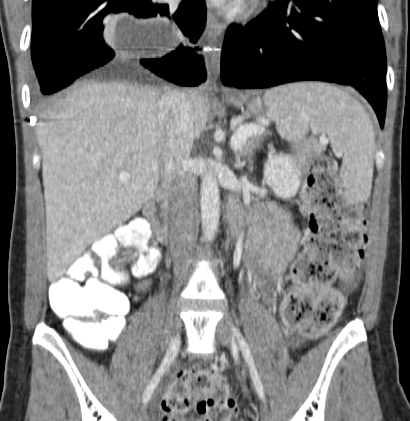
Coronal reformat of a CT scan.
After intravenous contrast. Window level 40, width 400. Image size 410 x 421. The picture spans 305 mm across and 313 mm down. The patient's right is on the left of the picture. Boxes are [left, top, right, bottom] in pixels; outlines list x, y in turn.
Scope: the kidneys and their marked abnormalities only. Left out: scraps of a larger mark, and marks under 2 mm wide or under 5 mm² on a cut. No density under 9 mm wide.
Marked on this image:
No right kidney on this image. Left kidney [262, 153, 301, 200].
The left kidney shows no marked abnormality here.